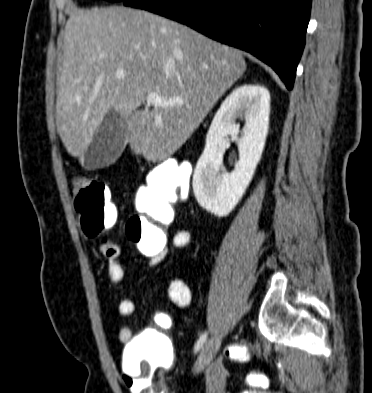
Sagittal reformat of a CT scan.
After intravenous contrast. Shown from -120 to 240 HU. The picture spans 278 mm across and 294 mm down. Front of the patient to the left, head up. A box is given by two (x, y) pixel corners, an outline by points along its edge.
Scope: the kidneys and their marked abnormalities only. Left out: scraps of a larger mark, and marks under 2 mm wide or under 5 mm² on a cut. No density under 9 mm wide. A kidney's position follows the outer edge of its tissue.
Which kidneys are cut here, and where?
The right renal parenchyma is at (191, 82)-(272, 219).
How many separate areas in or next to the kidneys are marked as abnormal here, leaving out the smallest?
None.
The right kidney shows no marked focal abnormality here.